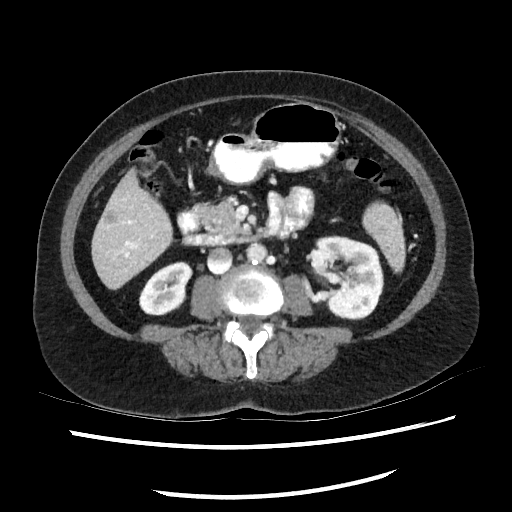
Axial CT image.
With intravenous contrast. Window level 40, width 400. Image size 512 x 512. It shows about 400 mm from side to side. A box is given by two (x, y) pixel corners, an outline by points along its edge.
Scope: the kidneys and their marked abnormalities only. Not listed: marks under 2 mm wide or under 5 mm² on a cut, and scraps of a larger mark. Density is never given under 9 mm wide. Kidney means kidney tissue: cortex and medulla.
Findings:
Right kidney (137, 260)-(194, 317), cut through its lower pole. Left kidney tissue: (315, 236)-(385, 320), cut through its interpolar region.
No focal abnormality is marked in the left kidney on this image.